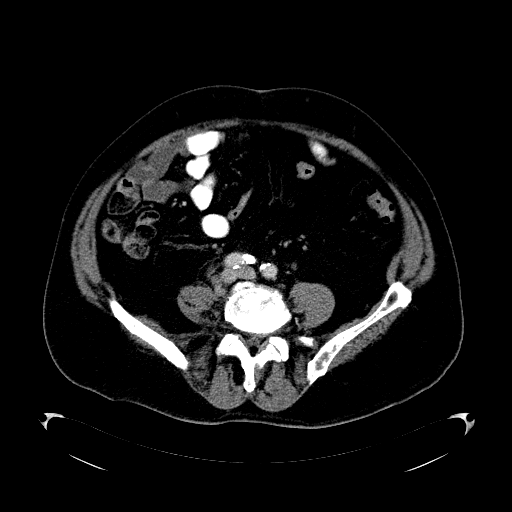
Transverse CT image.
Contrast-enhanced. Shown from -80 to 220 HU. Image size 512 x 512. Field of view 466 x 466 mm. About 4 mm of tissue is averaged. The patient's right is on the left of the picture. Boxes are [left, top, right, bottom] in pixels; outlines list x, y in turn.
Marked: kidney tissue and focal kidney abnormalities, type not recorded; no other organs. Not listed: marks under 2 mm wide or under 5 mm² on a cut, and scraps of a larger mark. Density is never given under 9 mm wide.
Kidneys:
No kidney is on this slice, which lies about 6 cm below the level of the kidneys.